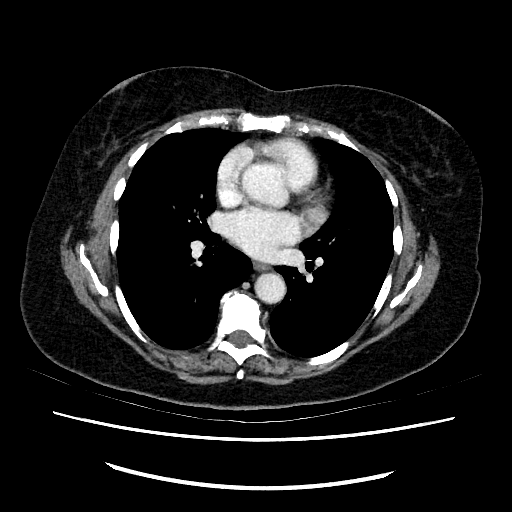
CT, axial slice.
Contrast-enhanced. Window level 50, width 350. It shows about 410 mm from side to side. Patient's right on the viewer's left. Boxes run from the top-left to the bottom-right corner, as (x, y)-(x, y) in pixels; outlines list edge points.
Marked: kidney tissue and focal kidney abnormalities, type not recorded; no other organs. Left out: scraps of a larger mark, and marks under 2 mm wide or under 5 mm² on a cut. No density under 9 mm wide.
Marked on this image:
The slice lies above the level of the kidneys, by roughly 11 cm; no kidney tissue is cut.